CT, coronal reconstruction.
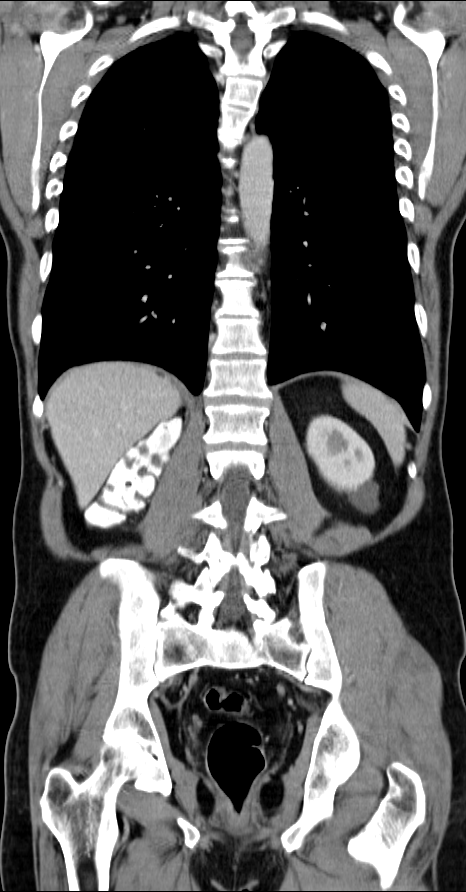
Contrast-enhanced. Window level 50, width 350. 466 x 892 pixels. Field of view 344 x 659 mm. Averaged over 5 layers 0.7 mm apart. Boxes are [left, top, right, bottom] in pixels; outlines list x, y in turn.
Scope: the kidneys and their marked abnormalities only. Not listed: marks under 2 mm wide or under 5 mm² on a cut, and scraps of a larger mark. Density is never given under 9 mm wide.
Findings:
No right kidney on this image. Left kidney tissue: outline [322, 414, 331, 414, 336, 420, 342, 421, 370, 447, 373, 453, 373, 478, 371, 480, 367, 480, 354, 491, 341, 492, 334, 486, 332, 486, 323, 477, 315, 462, 308, 453, 306, 446, 309, 429, 312, 422, 316, 420, 319, 415].
| Finding and side | Description | Size on this cut | Attenuation | Position |
|---|---|---|---|---|
| focal lesion, left kidney | lateral part | 25 by 22 mm | attenuation near 20 HU, near water density, darker than the nearby kidney tissue (about 140 HU) | [349, 479, 381, 515] |